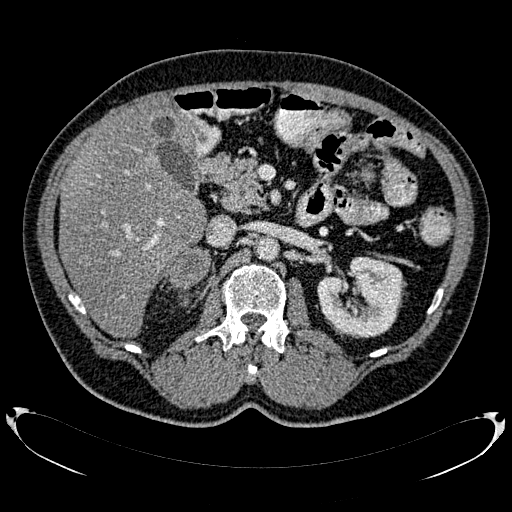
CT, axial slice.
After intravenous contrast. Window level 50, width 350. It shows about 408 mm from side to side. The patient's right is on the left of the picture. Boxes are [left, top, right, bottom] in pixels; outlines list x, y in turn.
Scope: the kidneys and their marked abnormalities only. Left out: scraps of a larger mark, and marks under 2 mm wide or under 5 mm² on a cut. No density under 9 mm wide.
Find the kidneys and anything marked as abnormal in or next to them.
No right kidney on this image. The left renal parenchyma is at [316, 255, 405, 339].
The left kidney shows no marked abnormality here.